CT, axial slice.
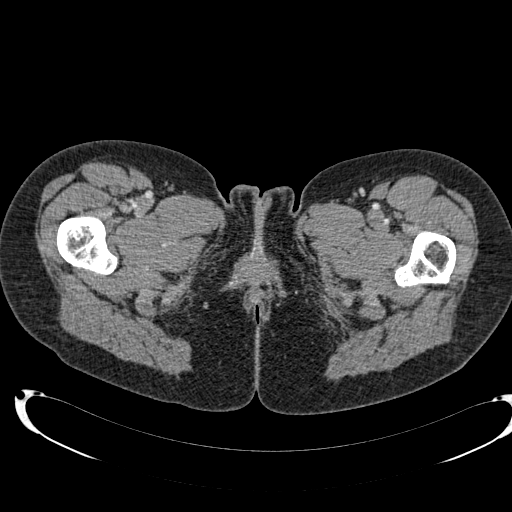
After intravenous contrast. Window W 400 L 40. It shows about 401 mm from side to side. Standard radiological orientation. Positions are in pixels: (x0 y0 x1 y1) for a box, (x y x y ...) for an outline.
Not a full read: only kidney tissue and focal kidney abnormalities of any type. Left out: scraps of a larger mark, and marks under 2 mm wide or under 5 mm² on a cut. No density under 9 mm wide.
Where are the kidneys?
No kidney is on this slice, which lies about 21 cm below the level of the kidneys.
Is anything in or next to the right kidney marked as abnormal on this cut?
No.
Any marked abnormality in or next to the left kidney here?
No.